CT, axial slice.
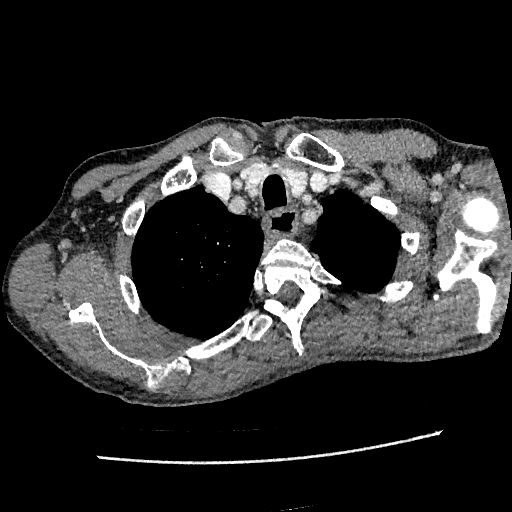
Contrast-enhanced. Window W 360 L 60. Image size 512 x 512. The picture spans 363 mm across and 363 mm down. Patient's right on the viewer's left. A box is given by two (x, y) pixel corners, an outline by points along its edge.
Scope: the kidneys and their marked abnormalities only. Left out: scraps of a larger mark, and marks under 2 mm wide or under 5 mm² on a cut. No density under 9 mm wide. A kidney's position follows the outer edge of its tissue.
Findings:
This slice is roughly 19 cm above the level of the kidneys and shows no kidney.